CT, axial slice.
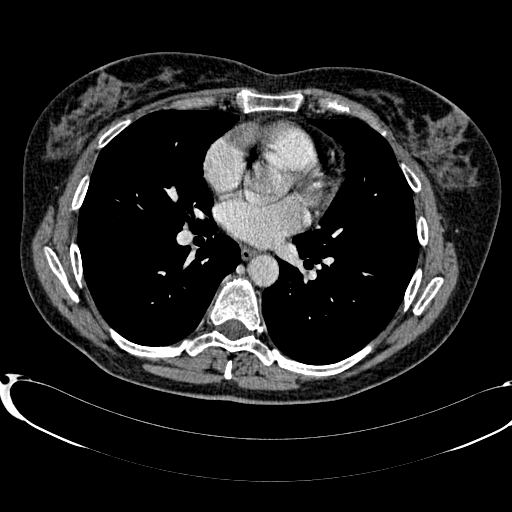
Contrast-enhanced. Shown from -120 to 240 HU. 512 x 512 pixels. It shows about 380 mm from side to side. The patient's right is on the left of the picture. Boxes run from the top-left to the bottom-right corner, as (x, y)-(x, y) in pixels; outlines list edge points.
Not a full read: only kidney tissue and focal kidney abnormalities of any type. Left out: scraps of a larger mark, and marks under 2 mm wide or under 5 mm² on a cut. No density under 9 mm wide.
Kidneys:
The slice lies above the level of the kidneys, by roughly 14 cm; no kidney tissue is cut.